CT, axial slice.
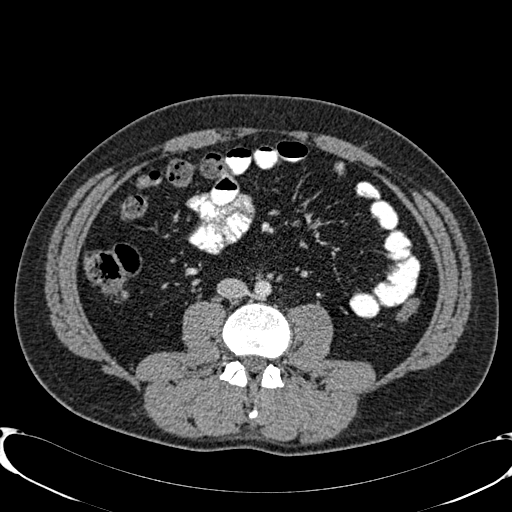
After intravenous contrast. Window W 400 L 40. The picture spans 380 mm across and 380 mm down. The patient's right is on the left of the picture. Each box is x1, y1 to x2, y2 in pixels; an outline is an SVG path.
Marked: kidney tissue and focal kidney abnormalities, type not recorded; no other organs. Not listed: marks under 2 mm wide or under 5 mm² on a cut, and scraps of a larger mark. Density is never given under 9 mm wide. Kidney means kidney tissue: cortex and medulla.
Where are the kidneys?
No kidney is on this slice, which lies less than 3 cm below the level of the kidneys.
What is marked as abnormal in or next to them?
None.